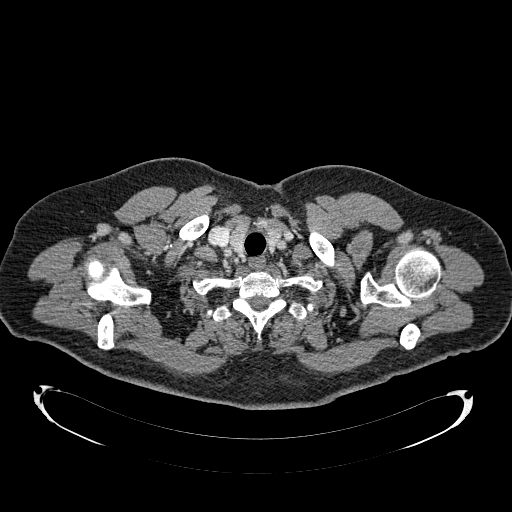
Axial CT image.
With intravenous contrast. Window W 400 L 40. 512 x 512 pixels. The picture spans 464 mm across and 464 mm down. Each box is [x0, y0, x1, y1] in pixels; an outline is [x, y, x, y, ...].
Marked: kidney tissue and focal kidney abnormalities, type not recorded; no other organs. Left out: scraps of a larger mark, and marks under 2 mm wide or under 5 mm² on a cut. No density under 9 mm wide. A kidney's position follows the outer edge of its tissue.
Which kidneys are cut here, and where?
The slice lies above the level of the kidneys, by about 28 cm; no kidney tissue is cut.
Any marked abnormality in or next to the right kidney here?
No.
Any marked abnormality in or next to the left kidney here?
No.